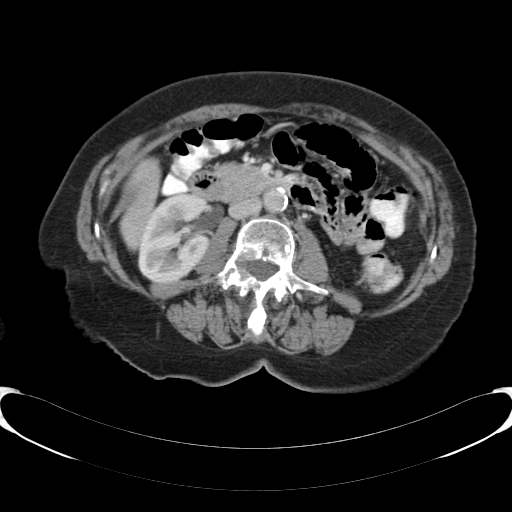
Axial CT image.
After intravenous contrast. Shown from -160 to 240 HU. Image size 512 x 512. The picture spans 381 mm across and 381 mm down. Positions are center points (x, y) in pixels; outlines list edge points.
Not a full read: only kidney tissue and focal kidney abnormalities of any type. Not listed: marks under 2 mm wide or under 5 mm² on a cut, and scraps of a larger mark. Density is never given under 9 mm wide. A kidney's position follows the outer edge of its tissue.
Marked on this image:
Right kidney tissue: outline (180, 194) (193, 195) (203, 200) (205, 203) (205, 209) (195, 219) (180, 219) (175, 224) (175, 228) (178, 231) (180, 245) (182, 247) (185, 246) (194, 236) (205, 237) (208, 240) (207, 246) (205, 252) (188, 272) (175, 280) (157, 281) (155, 279) (151, 279) (141, 271) (139, 263) (140, 249) (142, 246) (146, 230) (154, 212) (168, 200) (167, 198) (170, 196), at the level of its middle third. No left kidney on this image.
The right kidney shows no marked lesion here.